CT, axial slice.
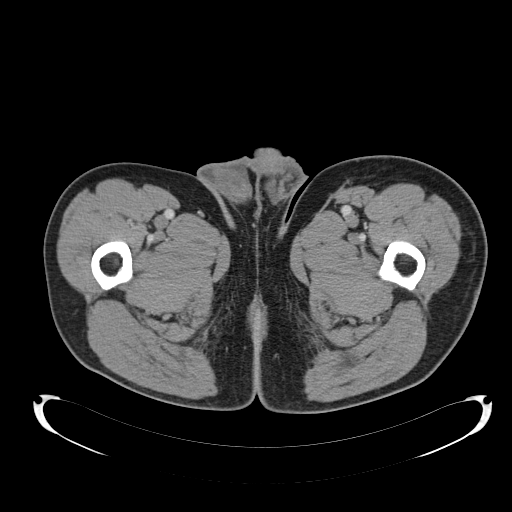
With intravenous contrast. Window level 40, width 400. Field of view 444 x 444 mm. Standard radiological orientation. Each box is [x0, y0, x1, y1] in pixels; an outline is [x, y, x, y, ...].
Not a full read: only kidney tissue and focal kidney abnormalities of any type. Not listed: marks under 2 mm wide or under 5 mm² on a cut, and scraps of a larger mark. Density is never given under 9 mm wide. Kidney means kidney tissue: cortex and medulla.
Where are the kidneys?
No kidney is on this slice, which lies roughly 26 cm below the level of the kidneys.
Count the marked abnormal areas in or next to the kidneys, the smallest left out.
None.